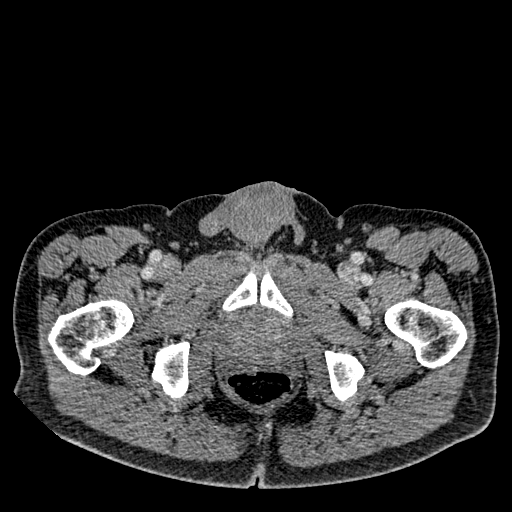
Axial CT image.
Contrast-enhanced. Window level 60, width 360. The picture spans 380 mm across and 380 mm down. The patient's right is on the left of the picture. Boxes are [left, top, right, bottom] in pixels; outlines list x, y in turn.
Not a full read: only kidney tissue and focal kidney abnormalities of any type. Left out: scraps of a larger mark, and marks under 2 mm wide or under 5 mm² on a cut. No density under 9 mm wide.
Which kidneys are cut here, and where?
This slice is about 19 cm below the level of the kidney and shows no kidney.
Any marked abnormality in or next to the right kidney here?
No.
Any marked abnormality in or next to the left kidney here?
No.